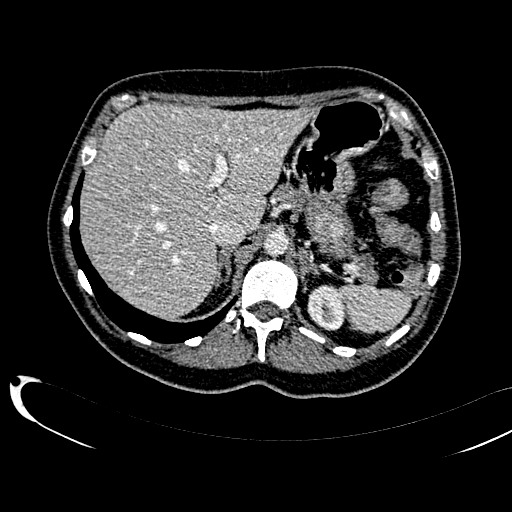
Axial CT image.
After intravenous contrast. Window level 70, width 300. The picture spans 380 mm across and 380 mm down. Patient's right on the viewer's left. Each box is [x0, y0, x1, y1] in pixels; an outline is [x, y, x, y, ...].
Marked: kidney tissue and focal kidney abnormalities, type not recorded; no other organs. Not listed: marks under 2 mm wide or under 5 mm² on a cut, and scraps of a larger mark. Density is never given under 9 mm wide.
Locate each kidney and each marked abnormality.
The right kidney ends at about this level. Left kidney tissue: outline [320, 287, 331, 288, 338, 294, 343, 302, 343, 320, 340, 327, 337, 329, 329, 330, 320, 326, 314, 321, 308, 312, 310, 296, 315, 290]; the slice crosses its upper pole.
No focal abnormality is recorded in the left kidney on this cut.